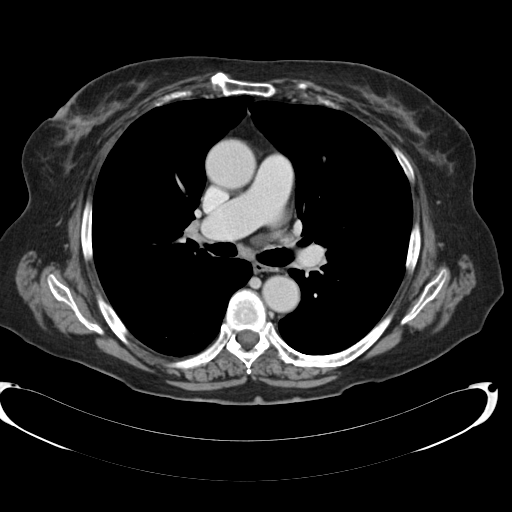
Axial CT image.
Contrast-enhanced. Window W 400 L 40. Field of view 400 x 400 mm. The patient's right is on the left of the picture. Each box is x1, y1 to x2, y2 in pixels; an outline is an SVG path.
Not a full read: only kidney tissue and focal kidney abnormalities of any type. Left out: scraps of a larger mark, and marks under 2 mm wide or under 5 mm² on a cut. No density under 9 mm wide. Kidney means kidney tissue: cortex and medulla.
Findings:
This slice is roughly 17 cm above the level of the kidneys and shows no kidney.